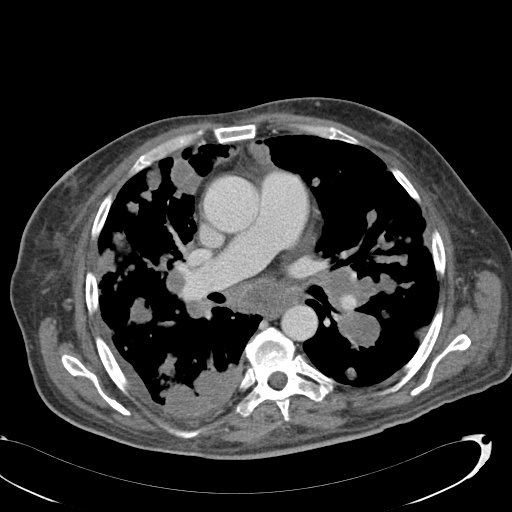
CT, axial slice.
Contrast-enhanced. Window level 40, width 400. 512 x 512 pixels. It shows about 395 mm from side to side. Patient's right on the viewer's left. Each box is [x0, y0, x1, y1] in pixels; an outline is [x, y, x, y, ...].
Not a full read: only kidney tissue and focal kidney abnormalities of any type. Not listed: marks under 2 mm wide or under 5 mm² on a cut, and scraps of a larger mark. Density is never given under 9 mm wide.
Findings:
No kidney is on this slice, which lies roughly 13 cm above the level of the kidneys.